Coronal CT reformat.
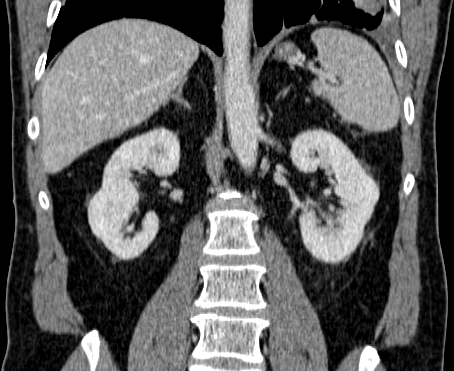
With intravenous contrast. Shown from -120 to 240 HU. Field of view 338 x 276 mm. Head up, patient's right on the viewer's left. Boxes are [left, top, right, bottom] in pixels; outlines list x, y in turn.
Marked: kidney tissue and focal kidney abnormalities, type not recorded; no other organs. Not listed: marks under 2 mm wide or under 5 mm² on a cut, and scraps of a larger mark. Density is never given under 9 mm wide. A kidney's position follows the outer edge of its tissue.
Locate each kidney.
Right kidney tissue: outline [156, 129, 166, 129, 173, 133, 179, 141, 180, 157, 178, 167, 172, 175, 169, 175, 167, 177, 154, 175, 150, 167, 134, 169, 131, 172, 131, 180, 137, 197, 135, 199, 132, 210, 124, 226, 126, 228, 132, 228, 132, 231, 126, 232, 124, 236, 126, 238, 128, 236, 133, 236, 143, 224, 147, 212, 155, 212, 157, 214, 158, 230, 152, 242, 137, 258, 133, 260, 121, 260, 118, 256, 116, 256, 111, 250, 106, 247, 104, 241, 96, 234, 90, 226, 88, 222, 88, 205, 90, 200, 95, 195, 102, 184, 104, 169, 108, 164, 110, 158, 113, 156, 113, 154, 128, 141, 131, 141, 136, 137, 140, 137, 145, 133, 151, 133]. Left kidney tissue: outline [310, 129, 320, 129, 322, 131, 328, 131, 337, 137, 351, 151, 366, 172, 377, 183, 379, 188, 378, 202, 375, 207, 373, 215, 364, 227, 363, 234, 359, 244, 352, 254, 337, 262, 323, 262, 316, 258, 308, 250, 301, 236, 300, 214, 302, 212, 307, 212, 309, 216, 313, 216, 318, 222, 324, 226, 327, 226, 329, 224, 336, 225, 339, 222, 340, 217, 338, 206, 338, 200, 340, 199, 337, 197, 334, 188, 337, 182, 337, 178, 332, 168, 329, 165, 321, 165, 318, 169, 314, 171, 301, 171, 297, 169, 291, 159, 292, 145, 298, 134, 301, 131, 308, 131].
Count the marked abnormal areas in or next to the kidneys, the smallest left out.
None.
No focal abnormality is marked in either kidney on this image.